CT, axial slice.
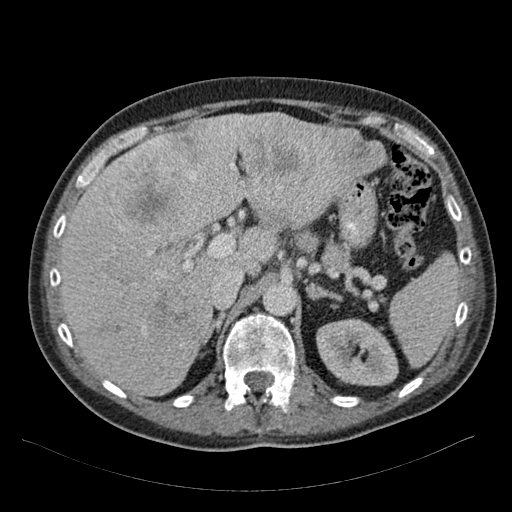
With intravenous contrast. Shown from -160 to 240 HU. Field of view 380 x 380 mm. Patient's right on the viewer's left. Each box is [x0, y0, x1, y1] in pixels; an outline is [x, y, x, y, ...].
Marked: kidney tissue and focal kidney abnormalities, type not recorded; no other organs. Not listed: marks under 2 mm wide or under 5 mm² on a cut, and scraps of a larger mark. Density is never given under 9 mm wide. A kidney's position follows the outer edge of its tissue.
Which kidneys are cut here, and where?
No right kidney on this image. Left kidney tissue: outline [348, 319, 359, 319, 365, 325, 368, 325, 371, 328, 374, 328, 379, 331, 388, 341, 397, 359, 397, 374, 391, 380, 392, 382, 390, 382, 389, 384, 385, 386, 373, 386, 355, 385, 351, 382, 342, 382, 331, 372, 328, 367, 327, 368, 326, 365, 325, 366, 325, 363, 323, 362, 322, 357, 320, 355, 320, 351, 318, 351, 317, 347, 317, 330, 328, 324, 333, 324, 338, 321]; the slice crosses its upper third.
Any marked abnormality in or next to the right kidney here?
No.
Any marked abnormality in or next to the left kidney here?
None to list on this cut.